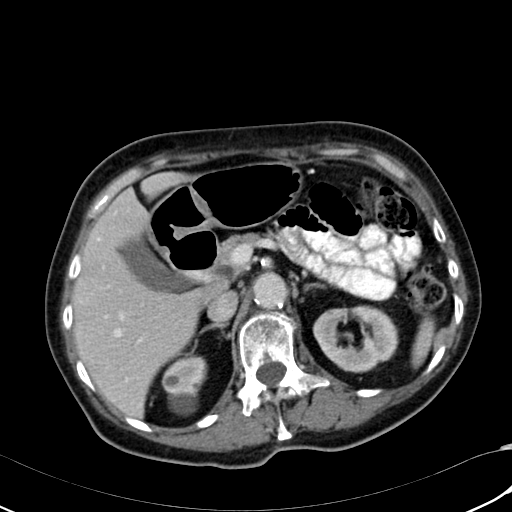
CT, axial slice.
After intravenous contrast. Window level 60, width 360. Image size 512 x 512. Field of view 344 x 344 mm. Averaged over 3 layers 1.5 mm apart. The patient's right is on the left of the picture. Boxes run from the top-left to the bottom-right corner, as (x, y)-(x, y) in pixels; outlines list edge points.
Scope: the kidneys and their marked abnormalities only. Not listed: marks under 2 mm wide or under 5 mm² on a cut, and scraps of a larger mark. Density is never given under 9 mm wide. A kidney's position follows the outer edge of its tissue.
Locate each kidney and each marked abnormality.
The right renal parenchyma is at (160, 357)-(209, 398), cut through its upper pole. The left renal parenchyma is at (311, 305)-(399, 374).
Abnormality of the right kidney, lateral part, 1.0 x 0.6 cm, at (164, 375)-(179, 387).
Abnormality of the right kidney, posterior part, 2.2 x 1.6 cm, at (166, 392)-(200, 417); about 10 HU inside, close to water in density.
Right renal abnormality, at (193, 382)-(202, 391); smaller than 5 mm in this plane.
Left renal abnormality, at (326, 309)-(333, 315); smaller than 5 mm in this plane.